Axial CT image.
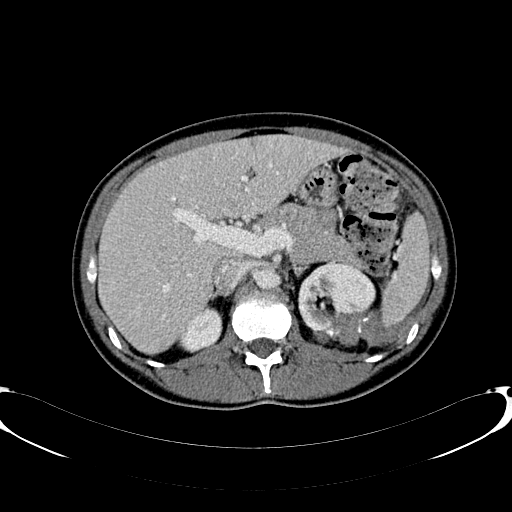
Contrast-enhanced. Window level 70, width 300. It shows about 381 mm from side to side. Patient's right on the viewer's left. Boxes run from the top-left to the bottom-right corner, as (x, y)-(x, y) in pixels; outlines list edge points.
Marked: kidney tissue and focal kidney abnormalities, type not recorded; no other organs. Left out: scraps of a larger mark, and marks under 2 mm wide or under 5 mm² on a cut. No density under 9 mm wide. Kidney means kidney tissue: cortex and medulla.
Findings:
Right kidney tissue: (179, 309)-(224, 353), cut through its upper pole. Left kidney tissue: outline (325, 265) (347, 265) (349, 267) (356, 269) (369, 279) (373, 285) (375, 295) (373, 301) (364, 312) (358, 312) (355, 314) (343, 314) (340, 317) (340, 319) (335, 322) (327, 331) (315, 331) (306, 324) (299, 310) (299, 294) (303, 283) (318, 268).
The left kidney has a focal abnormality of 74 x 27 mm, posterolateral part, outline (372, 310) (378, 311) (379, 321) (382, 322) (386, 327) (388, 327) (395, 323) (411, 323) (411, 326) (408, 327) (397, 338) (386, 345) (369, 345) (369, 343) (361, 337) (360, 338) (358, 344) (354, 346) (347, 346) (335, 340) (330, 340) (328, 343) (321, 343) (317, 341) (312, 334) (317, 331) (326, 331) (334, 322) (340, 318) (342, 314) (354, 314) (357, 312) (368, 313); average density 70 HU, lower than the kidney tissue beside it (about 135 HU).
No focal abnormality is marked in the right kidney on this image.